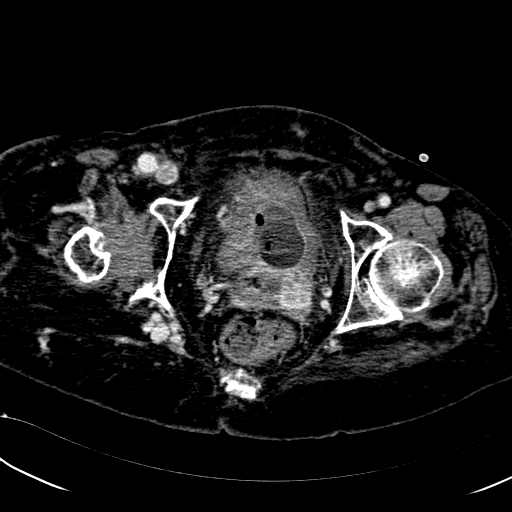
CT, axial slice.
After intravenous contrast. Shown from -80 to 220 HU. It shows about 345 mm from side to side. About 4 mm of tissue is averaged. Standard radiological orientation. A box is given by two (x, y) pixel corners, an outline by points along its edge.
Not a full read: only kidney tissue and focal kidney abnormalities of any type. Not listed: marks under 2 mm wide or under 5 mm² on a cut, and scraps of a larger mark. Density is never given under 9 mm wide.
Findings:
This slice is about 18 cm below the level of the kidney and shows no kidney.